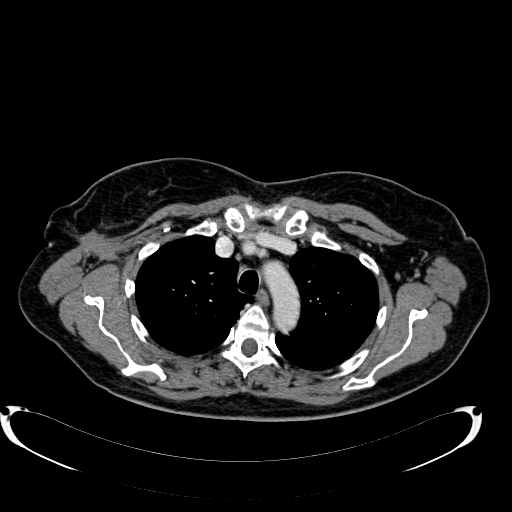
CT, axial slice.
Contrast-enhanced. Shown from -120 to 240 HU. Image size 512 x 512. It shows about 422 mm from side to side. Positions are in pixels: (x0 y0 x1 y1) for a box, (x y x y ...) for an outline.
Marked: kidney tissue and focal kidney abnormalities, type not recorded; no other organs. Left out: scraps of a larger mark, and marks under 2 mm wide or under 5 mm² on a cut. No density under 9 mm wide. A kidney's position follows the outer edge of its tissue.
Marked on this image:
The slice lies above the level of the kidneys, by about 18 cm; no kidney tissue is cut.